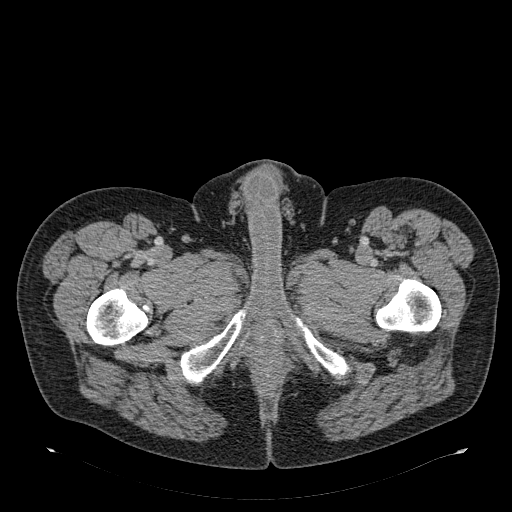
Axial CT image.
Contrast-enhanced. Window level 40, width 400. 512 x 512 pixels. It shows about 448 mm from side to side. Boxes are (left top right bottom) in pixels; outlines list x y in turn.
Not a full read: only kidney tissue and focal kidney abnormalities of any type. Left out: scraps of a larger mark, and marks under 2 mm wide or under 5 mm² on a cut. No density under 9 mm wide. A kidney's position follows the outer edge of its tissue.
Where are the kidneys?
This slice is about 28 cm below the level of the kidneys and shows no kidney.
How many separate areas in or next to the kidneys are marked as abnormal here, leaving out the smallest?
None.